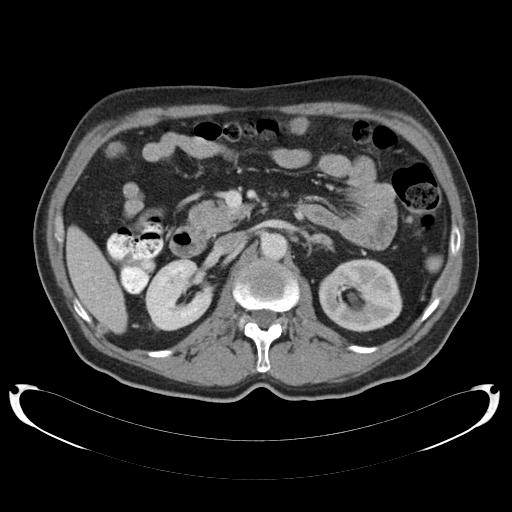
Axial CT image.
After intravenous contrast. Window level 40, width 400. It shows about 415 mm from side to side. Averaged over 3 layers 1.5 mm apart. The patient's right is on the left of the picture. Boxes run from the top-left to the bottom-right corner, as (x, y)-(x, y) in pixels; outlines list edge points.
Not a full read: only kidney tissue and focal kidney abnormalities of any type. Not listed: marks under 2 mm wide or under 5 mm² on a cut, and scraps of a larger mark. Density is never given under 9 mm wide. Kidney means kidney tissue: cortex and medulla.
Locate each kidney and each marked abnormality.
Right kidney tissue: (144, 258)-(214, 333); the slice crosses its mid portion. Left kidney tissue: (317, 257)-(403, 334).
No focal abnormality is recorded in either kidney on this cut.